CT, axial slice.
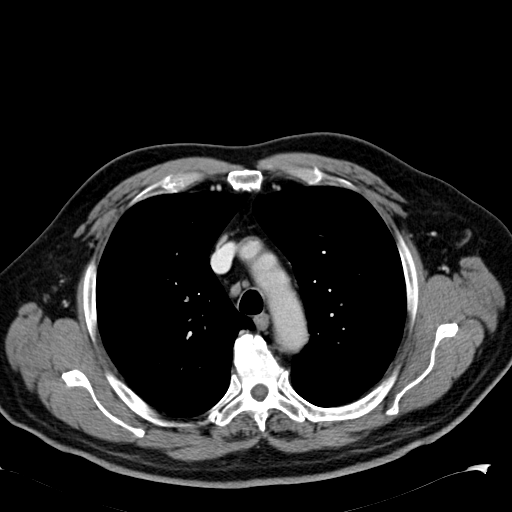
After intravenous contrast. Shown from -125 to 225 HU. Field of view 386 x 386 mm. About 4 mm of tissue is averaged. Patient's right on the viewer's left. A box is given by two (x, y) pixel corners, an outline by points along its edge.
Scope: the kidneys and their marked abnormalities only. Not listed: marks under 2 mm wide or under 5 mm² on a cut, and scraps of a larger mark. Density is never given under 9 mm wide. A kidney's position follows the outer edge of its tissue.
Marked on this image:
No kidney is on this slice, which lies about 24 cm above the level of the kidney.